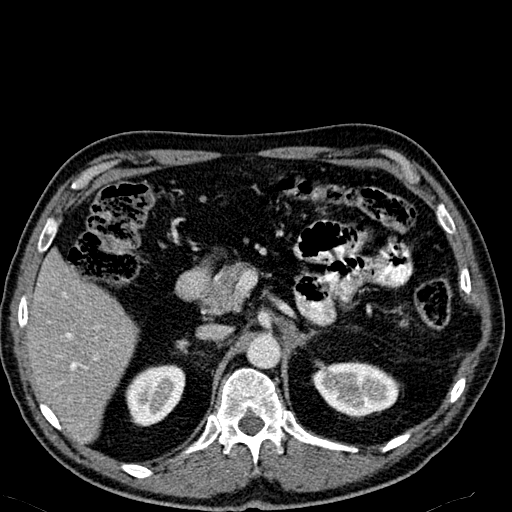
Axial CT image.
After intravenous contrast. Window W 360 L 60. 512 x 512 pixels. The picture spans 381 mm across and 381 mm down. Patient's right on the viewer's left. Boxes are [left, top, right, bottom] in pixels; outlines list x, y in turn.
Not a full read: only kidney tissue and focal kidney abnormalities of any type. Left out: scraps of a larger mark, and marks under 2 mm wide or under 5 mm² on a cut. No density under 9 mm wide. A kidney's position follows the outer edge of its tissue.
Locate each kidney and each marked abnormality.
Right kidney tissue: outline [159, 367, 176, 367, 183, 371, 183, 394, 181, 395, 179, 403, 164, 418, 162, 418, 160, 421, 150, 423, 149, 425, 141, 425, 140, 423, 134, 421, 132, 411, 129, 407, 129, 387, 132, 385, 134, 379, 142, 372, 150, 370, 151, 368], cut through its upper pole. Left kidney tissue: outline [341, 363, 368, 364, 369, 366, 379, 368, 380, 370, 386, 372, 398, 384, 398, 396, 396, 397, 395, 402, 386, 410, 376, 411, 375, 413, 364, 415, 363, 417, 352, 417, 351, 415, 341, 413, 340, 411, 333, 409, 331, 405, 323, 398, 323, 396, 317, 390, 316, 385, 314, 384, 314, 375, 325, 367], at the level of its upper pole.
No focal abnormality is marked in either kidney on this image.